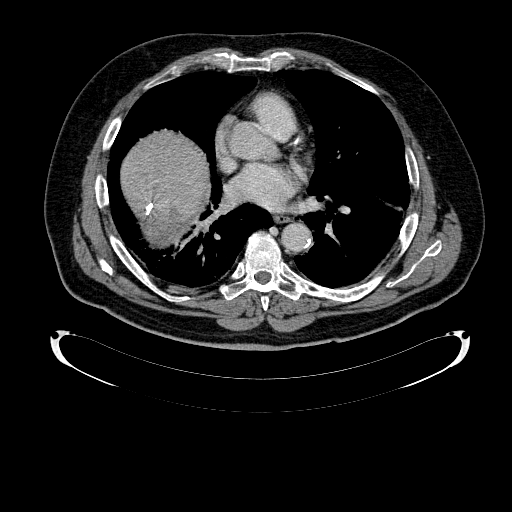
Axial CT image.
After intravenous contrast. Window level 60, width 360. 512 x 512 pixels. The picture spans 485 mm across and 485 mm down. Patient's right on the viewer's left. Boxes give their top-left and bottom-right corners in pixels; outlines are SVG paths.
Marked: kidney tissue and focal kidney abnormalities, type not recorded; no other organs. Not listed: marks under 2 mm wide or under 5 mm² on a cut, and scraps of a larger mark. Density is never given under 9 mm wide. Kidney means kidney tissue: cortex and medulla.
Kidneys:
The slice lies above the level of the kidneys, by roughly 12 cm; no kidney tissue is cut.